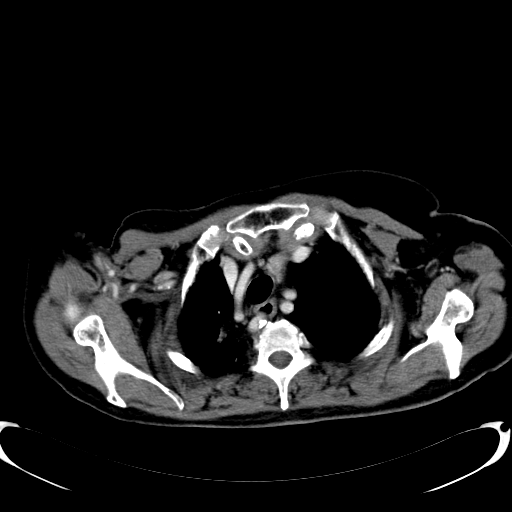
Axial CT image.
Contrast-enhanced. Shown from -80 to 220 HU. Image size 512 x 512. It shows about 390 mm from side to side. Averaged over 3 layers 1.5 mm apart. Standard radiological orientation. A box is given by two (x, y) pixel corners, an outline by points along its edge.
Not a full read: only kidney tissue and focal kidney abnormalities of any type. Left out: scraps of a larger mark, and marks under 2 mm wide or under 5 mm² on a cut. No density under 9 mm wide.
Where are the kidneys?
This slice is about 24 cm above the level of the kidney and shows no kidney.
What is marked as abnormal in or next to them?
None.